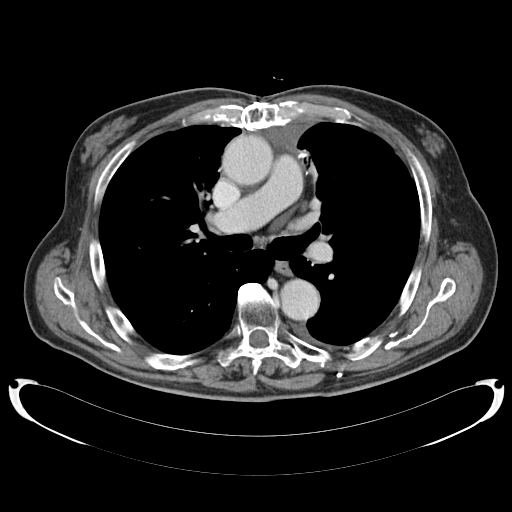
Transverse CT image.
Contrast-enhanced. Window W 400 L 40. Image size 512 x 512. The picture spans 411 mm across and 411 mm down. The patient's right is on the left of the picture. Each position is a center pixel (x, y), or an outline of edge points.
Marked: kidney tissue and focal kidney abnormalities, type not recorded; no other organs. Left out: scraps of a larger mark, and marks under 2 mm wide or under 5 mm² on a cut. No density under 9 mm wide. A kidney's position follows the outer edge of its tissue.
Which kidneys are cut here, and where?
No kidney is on this slice, which lies about 16 cm above the level of the kidneys.
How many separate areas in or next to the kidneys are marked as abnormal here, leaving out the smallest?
None.